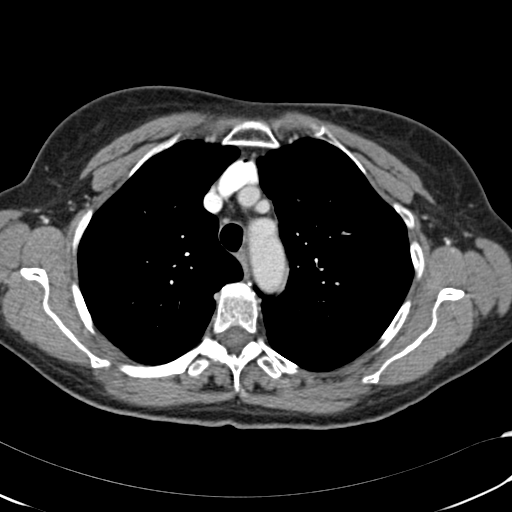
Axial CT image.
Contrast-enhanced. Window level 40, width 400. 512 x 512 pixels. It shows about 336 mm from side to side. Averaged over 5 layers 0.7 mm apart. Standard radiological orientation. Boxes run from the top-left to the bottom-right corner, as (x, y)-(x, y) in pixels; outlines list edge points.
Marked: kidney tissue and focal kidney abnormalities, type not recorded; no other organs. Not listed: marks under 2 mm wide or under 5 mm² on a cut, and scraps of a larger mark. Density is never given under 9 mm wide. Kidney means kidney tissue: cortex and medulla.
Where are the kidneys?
The slice lies above the level of the kidneys, by about 20 cm; no kidney tissue is cut.
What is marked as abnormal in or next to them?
None.